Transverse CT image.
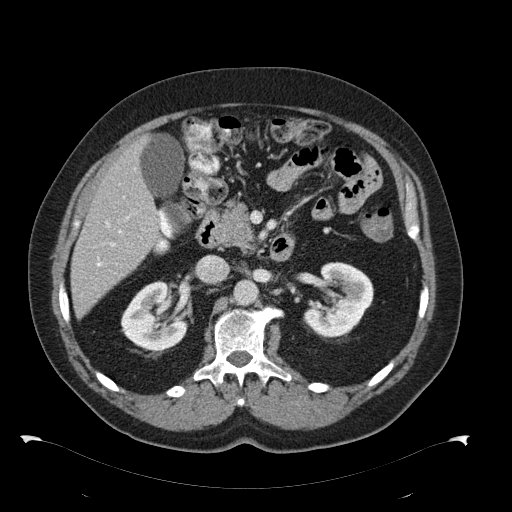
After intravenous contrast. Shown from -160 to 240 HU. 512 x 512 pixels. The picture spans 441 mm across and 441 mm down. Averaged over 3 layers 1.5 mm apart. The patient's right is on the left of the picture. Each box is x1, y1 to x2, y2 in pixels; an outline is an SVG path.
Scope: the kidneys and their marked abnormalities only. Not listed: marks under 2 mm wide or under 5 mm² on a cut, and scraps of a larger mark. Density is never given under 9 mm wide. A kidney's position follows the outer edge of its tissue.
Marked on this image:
Right kidney tissue: x1=120 y1=280 x2=189 y2=353, cut through its middle third. Left kidney x1=302 y1=260 x2=375 y2=339; the slice crosses its middle third.
No focal abnormality is marked in either kidney on this image.